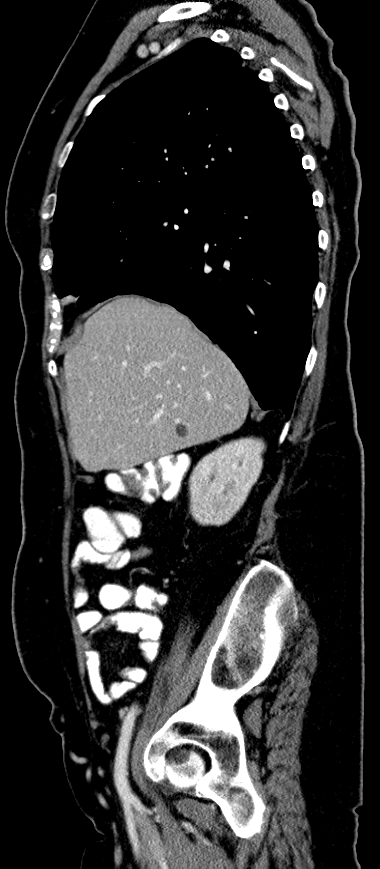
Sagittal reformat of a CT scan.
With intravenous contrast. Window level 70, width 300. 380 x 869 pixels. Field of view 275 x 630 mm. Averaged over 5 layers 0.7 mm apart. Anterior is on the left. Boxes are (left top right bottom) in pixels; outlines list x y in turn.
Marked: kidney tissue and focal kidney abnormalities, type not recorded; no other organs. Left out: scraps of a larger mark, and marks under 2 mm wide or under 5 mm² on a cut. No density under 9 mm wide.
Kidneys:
Right kidney tissue: outline (241 438 261 439 264 441 266 446 262 454 264 457 264 465 258 478 258 481 252 488 247 501 242 505 238 513 230 522 220 526 209 526 201 524 193 517 189 507 190 476 195 466 202 457 229 441).
No focal abnormality is marked in the right kidney on this image.